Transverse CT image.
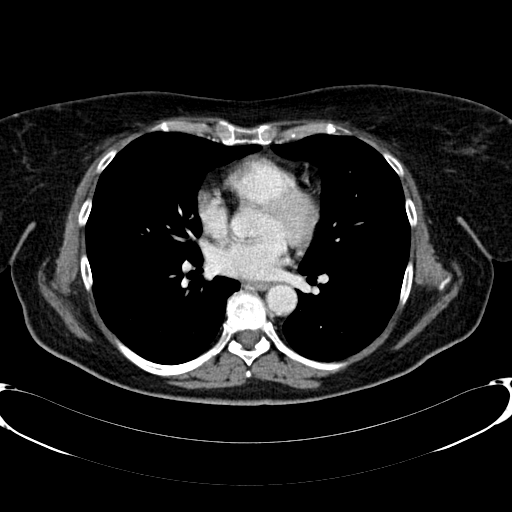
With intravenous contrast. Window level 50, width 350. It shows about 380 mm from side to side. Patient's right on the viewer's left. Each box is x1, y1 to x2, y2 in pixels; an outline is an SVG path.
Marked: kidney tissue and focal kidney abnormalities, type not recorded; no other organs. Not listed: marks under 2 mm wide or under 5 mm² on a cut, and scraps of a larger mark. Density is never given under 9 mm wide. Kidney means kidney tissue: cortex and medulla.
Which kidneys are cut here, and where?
The slice lies above the level of the kidney, by roughly 13 cm; no kidney tissue is cut.
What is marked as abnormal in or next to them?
None.